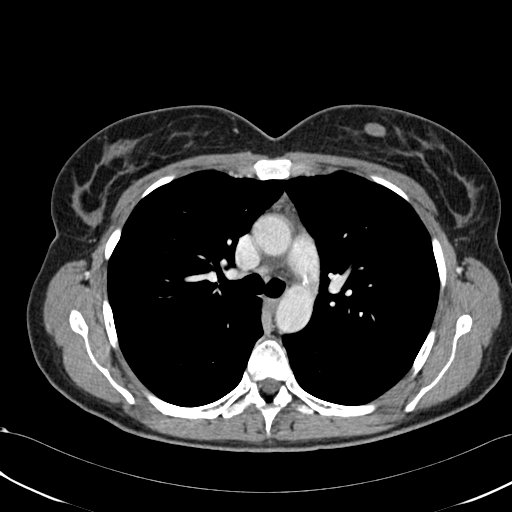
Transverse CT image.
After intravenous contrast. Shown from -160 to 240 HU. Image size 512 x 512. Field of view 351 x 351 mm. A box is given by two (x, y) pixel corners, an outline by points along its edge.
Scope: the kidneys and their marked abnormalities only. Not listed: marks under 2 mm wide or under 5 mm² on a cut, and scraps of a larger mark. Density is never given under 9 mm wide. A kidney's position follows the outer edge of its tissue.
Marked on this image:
This slice is about 15 cm above the level of the kidneys and shows no kidney.